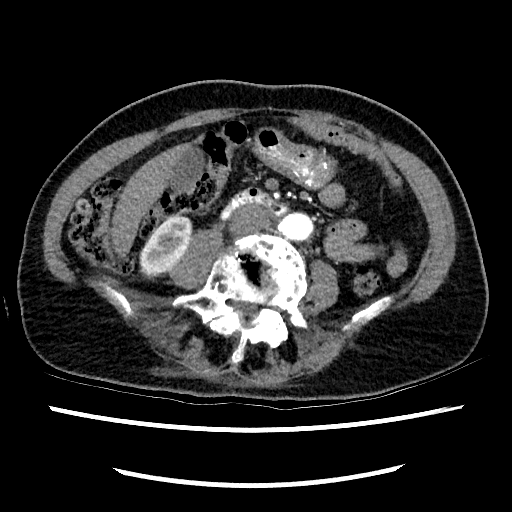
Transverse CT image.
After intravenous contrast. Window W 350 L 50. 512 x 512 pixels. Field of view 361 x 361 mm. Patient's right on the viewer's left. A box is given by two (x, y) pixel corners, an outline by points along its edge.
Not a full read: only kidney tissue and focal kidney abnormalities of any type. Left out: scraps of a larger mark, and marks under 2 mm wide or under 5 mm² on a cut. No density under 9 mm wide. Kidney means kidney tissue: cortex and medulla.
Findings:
Right kidney (140, 215)-(193, 276); the slice crosses its lower pole. The left kidney is not seen on this cut.
No focal abnormality is marked in the right kidney on this image.